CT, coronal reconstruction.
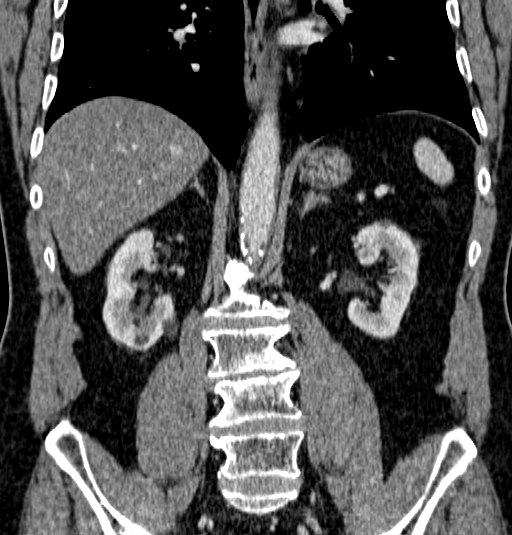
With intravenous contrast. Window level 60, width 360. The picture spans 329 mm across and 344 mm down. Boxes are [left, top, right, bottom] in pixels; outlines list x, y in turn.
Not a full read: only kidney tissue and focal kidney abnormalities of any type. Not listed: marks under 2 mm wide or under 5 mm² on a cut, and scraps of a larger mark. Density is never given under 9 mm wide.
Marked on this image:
Right kidney tissue: outline [140, 231, 146, 231, 152, 234, 153, 245, 151, 252, 149, 254, 150, 266, 148, 271, 136, 271, 132, 275, 130, 290, 133, 293, 133, 297, 132, 303, 129, 305, 128, 309, 130, 311, 131, 316, 133, 318, 135, 316, 134, 313, 140, 313, 141, 315, 149, 315, 152, 312, 152, 308, 154, 307, 156, 302, 159, 299, 161, 299, 165, 294, 170, 294, 170, 298, 172, 300, 172, 312, 174, 317, 168, 318, 166, 320, 164, 326, 164, 333, 156, 343, 147, 350, 139, 350, 138, 347, 140, 345, 146, 345, 151, 339, 151, 337, 144, 329, 141, 329, 134, 338, 136, 341, 135, 344, 137, 348, 129, 348, 124, 343, 122, 343, 109, 333, 107, 324, 104, 320, 104, 306, 106, 304, 105, 301, 108, 297, 107, 281, 110, 274, 109, 266, 114, 257, 117, 255, 117, 250, 124, 244, 129, 234, 138, 233]. Left kidney tissue: outline [375, 223, 378, 223, 384, 229, 386, 229, 391, 224, 396, 226, 412, 243, 419, 257, 417, 280, 410, 293, 409, 303, 404, 311, 400, 327, 393, 336, 390, 336, 388, 338, 379, 338, 363, 329, 356, 327, 348, 315, 350, 302, 352, 299, 360, 299, 364, 301, 369, 310, 379, 310, 380, 306, 384, 302, 384, 298, 382, 295, 387, 290, 393, 275, 397, 270, 396, 263, 387, 254, 380, 255, 378, 261, 375, 261, 371, 264, 362, 264, 360, 261, 360, 245, 357, 239, 361, 234, 361, 231].
- Right renal focal lesion, at [133, 328, 152, 346]; seen only at its margin on this cut.
- 13 mm focal lesion of the right kidney, medial lower third, at [163, 316, 179, 338]; mean about 0 HU, lower than the kidney tissue beside it (about 130 HU).
- The left kidney has a focal lesion of 7 mm, at [378, 218, 391, 230].